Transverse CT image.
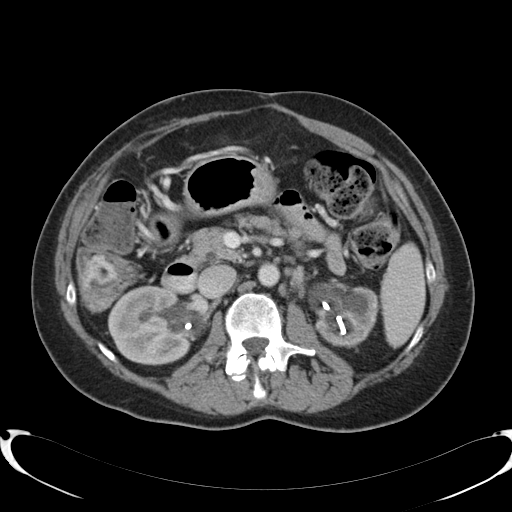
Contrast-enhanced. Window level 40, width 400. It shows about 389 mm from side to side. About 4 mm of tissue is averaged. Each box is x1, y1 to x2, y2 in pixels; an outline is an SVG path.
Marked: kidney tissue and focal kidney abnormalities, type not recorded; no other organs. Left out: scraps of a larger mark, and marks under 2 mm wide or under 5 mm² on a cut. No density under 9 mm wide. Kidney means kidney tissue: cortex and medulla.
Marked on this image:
The right renal parenchyma is at x1=106 y1=284 x2=192 y2=368, cut through its mid portion. The left renal parenchyma is at x1=314 y1=285 x2=379 y2=348, at the level of its mid portion.
No focal abnormality is marked in either kidney on this image.